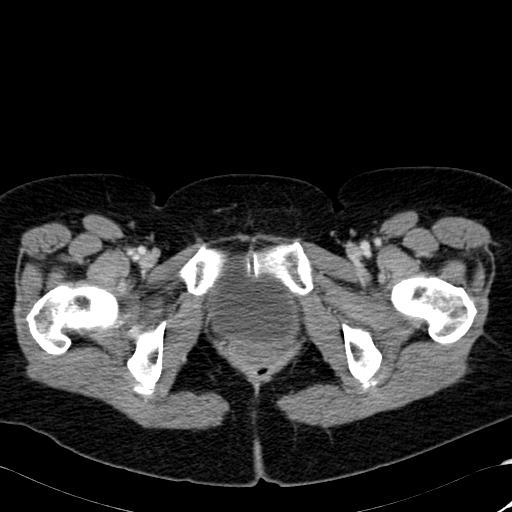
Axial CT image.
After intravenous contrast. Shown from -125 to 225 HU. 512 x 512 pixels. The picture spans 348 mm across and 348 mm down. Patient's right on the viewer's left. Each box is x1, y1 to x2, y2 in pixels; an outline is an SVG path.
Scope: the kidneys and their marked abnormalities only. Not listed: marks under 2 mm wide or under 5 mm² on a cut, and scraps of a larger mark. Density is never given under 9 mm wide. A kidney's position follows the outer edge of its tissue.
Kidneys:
This slice is roughly 16 cm below the level of the kidneys and shows no kidney.